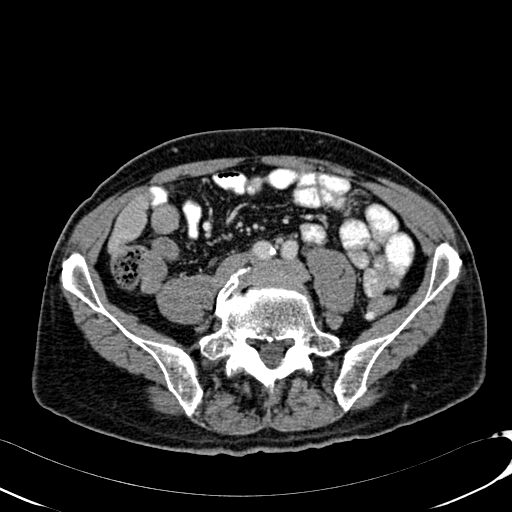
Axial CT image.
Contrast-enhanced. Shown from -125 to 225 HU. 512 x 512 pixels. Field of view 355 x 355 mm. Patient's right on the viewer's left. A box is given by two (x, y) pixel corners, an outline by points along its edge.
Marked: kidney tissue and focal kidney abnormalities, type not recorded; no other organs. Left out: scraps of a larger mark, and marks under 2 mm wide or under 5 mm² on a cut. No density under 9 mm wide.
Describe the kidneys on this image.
No kidney is on this slice, which lies roughly 4 cm below the level of the kidneys.